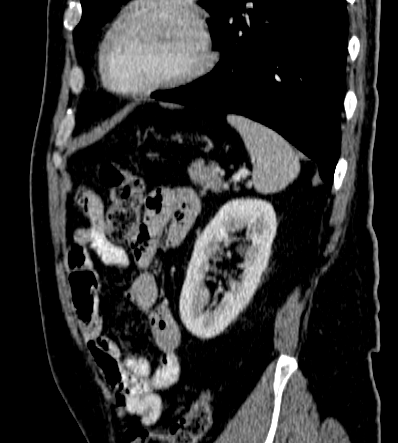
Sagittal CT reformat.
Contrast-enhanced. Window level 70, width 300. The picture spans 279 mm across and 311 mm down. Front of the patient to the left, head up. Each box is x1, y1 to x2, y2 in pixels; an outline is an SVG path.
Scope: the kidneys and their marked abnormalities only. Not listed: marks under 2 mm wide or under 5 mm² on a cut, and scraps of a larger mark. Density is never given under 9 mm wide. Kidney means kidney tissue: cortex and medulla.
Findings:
The left renal parenchyma is at x1=178 y1=197 x2=279 y2=342.
No focal abnormality is recorded in the left kidney on this cut.